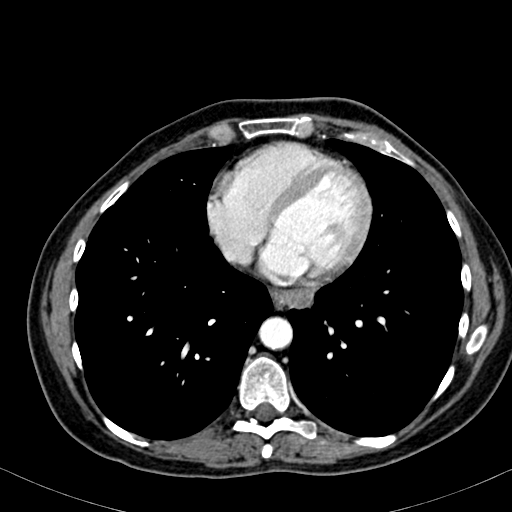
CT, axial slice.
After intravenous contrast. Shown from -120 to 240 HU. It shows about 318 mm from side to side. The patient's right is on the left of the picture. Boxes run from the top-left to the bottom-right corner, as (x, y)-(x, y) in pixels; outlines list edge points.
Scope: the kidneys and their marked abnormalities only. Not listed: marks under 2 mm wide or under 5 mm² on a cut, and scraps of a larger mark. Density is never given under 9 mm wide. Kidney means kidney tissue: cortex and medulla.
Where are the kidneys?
This slice is about 9 cm above the level of the kidneys and shows no kidney.
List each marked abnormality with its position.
None.